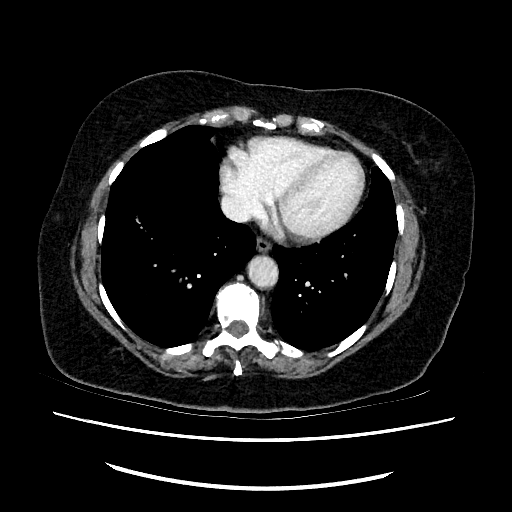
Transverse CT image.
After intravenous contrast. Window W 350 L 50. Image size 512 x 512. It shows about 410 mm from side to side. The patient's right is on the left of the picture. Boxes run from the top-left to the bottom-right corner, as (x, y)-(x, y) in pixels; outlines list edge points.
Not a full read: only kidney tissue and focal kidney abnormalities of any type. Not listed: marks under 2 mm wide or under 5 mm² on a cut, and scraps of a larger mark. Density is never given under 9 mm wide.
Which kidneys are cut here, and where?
No kidney is on this slice, which lies about 7 cm above the level of the kidneys.
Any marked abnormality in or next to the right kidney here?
No.
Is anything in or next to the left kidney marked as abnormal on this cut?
No.